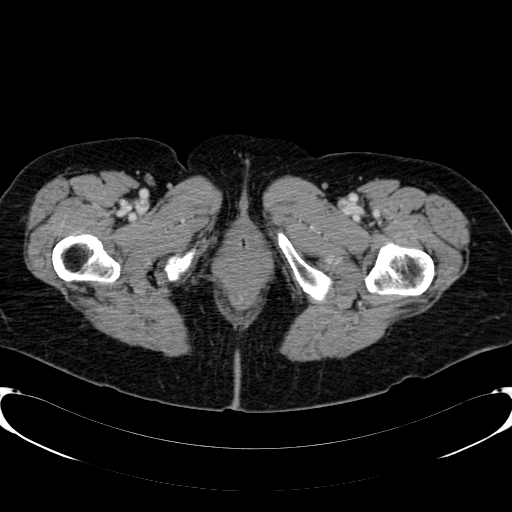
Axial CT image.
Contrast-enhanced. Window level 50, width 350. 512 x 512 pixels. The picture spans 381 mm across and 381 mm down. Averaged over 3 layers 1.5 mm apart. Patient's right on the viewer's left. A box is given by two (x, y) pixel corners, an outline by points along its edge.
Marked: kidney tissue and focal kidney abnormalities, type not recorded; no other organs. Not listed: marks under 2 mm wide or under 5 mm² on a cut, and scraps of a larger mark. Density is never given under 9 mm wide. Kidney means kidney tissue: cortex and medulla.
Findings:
This slice is roughly 20 cm below the level of the kidneys and shows no kidney.